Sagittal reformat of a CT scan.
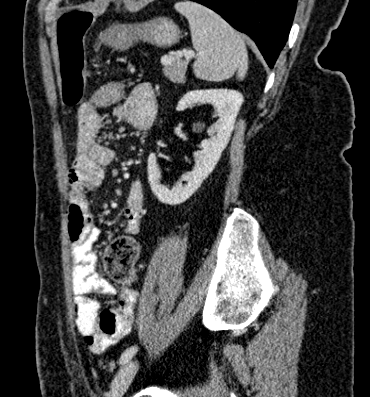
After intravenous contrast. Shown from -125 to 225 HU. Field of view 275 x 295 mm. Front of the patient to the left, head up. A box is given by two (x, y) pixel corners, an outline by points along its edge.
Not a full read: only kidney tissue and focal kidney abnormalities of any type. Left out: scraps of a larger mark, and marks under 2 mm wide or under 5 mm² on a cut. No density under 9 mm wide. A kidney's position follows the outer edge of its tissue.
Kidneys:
Left kidney tissue: outline (210, 89) (236, 90) (242, 96) (243, 102) (235, 122) (234, 130) (232, 132) (227, 146) (224, 148) (213, 170) (188, 199) (179, 204) (163, 203) (155, 196) (150, 187) (148, 178) (148, 159) (151, 156) (154, 157) (156, 167) (163, 174) (161, 178) (161, 182) (167, 187) (170, 188) (177, 183) (183, 184) (185, 182) (184, 174) (192, 169) (195, 160) (195, 153) (200, 148) (201, 143) (204, 139) (208, 136) (208, 129) (216, 122) (217, 116) (215, 107) (208, 103) (195, 103) (189, 108) (181, 111) (178, 111) (178, 103) (191, 90).
No lesion is recorded in the left kidney on this cut.